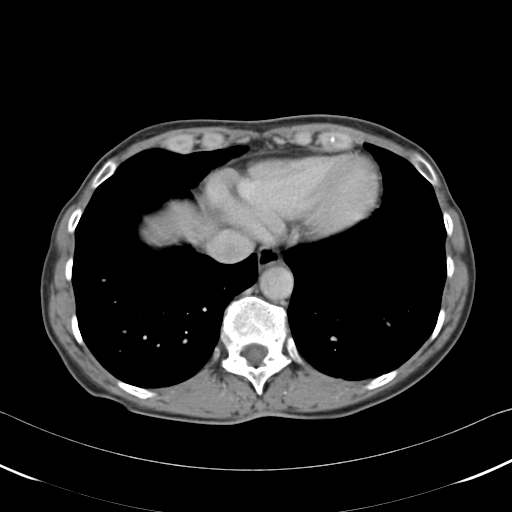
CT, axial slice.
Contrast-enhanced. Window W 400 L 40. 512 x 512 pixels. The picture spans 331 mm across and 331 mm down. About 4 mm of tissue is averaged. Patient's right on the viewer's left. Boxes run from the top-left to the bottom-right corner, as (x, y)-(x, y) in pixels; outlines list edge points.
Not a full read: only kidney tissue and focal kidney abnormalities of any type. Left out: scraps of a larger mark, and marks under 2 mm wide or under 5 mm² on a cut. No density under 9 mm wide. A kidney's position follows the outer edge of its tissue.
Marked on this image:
This slice is roughly 5 cm above the level of the kidneys and shows no kidney.